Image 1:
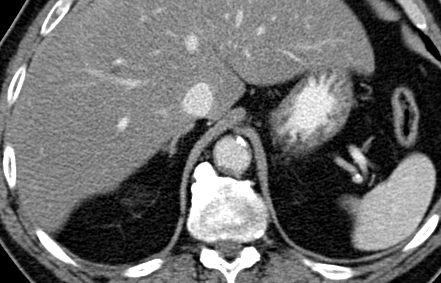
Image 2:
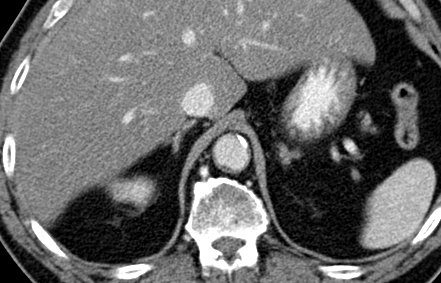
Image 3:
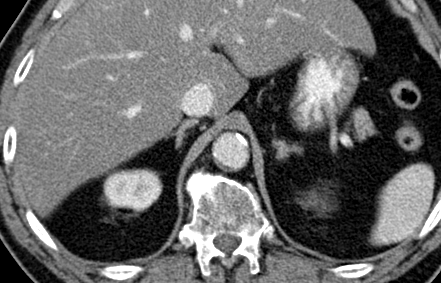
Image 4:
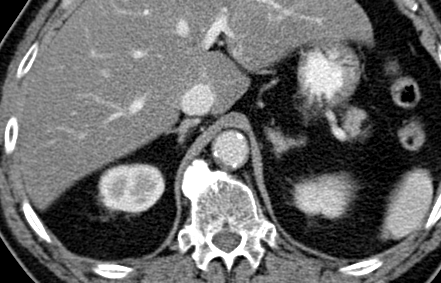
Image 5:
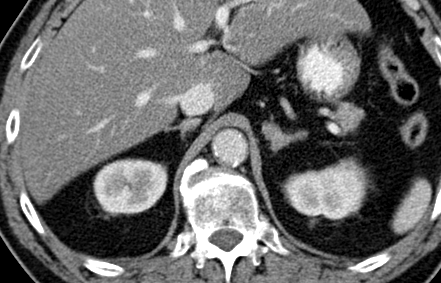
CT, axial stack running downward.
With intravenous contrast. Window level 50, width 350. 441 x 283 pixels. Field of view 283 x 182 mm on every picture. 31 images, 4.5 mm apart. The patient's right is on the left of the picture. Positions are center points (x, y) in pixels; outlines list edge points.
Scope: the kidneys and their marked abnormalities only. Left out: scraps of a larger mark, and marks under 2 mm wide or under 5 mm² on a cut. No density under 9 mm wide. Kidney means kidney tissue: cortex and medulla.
The right kidney comes into view on image 2. The left kidney comes into view on image 4. Image 4: right kidney center (131, 188) and left kidney center (322, 197).
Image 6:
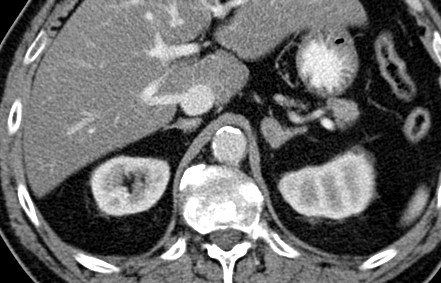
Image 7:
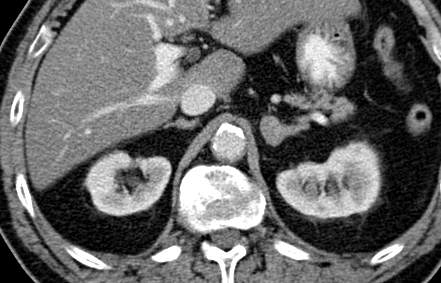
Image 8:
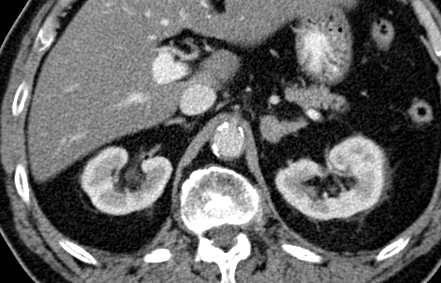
Image 6: right kidney center (129, 186) and left kidney center (326, 185). Focal lesion of the left kidney, anterolateral part, at the junction of the interpolar region and upper pole, 8 mm, on image 6 at center (357, 151).
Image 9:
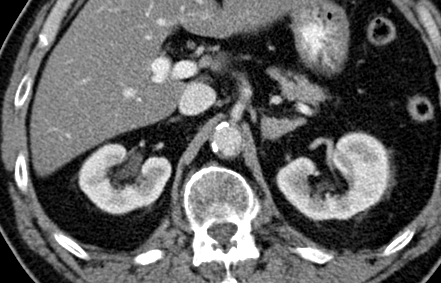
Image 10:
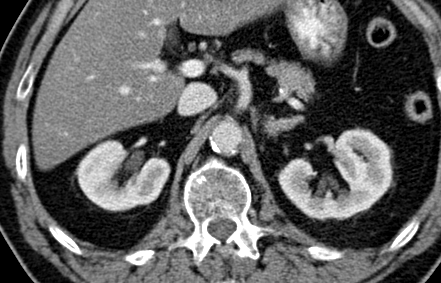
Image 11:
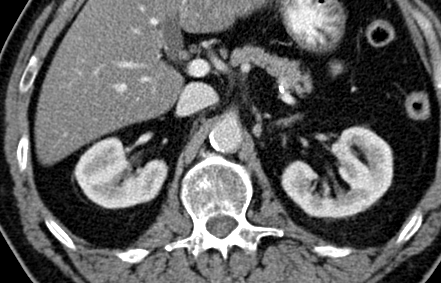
Image 10: right kidney center (123, 177) and left kidney center (334, 174). No focal lesion is marked on images 9 to 11.
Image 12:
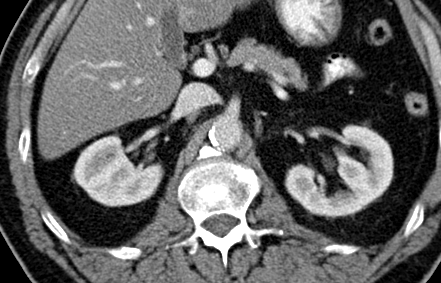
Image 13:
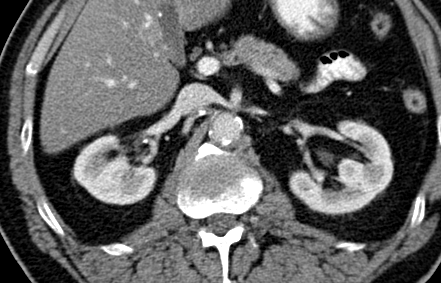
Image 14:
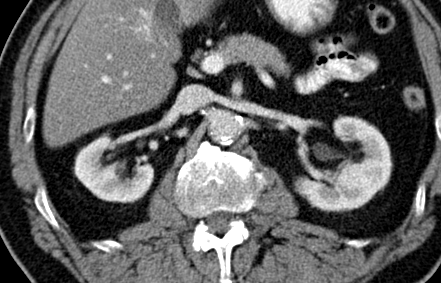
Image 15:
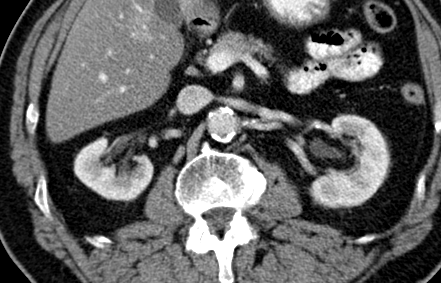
Image 14: right kidney center (114, 169) and left kidney center (344, 163).
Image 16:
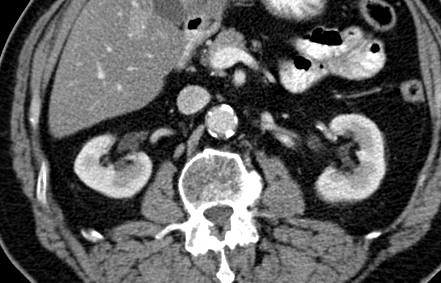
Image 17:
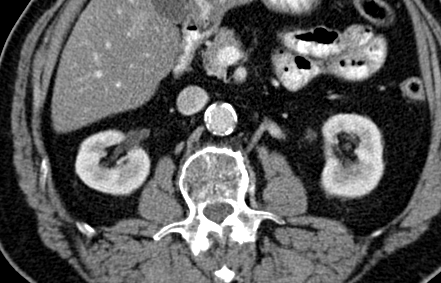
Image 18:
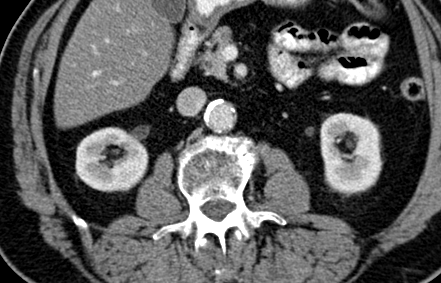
Image 18: right kidney center (112, 159) and left kidney center (350, 153). Images 16 to 18: no focal lesion recorded.
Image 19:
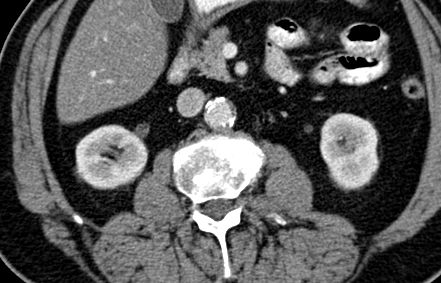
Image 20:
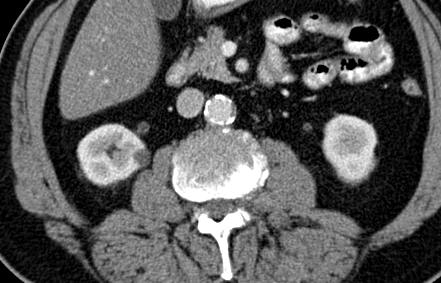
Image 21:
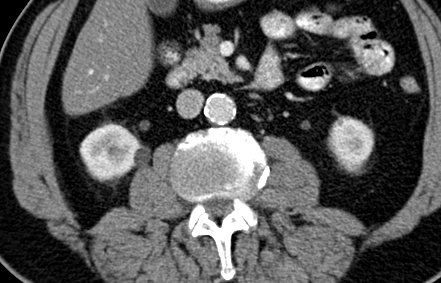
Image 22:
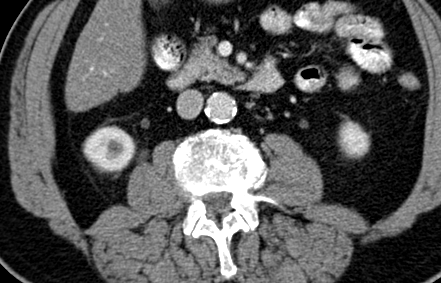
On image 19, right kidney center (111, 156) and left kidney center (349, 150). Focal lesion of the left kidney, seen on image 21, center (340, 123); smaller than 5 mm in this plane. The right kidney has a focal lesion of 15 mm, medial lower pole, on images 20 to 22, widest on image 21 at center (143, 158); average density 5 HU, close to water in density. A further focal lesion on the right goes on past image 22. The left kidney ends on image 22.
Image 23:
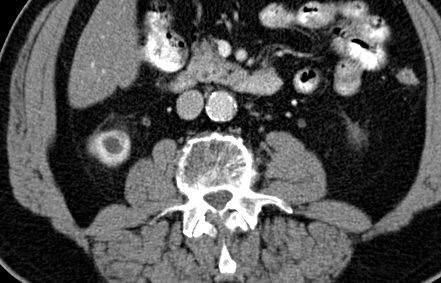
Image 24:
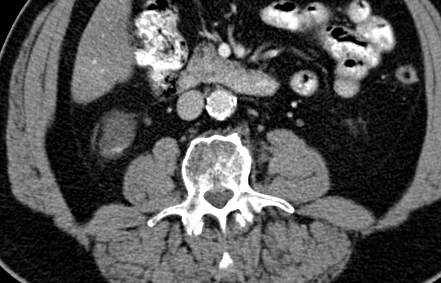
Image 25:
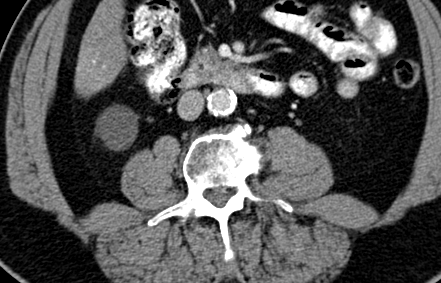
The right kidney shows a focal lesion that goes on past image 25. The right kidney ends on image 23.
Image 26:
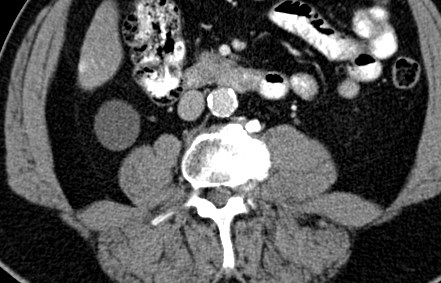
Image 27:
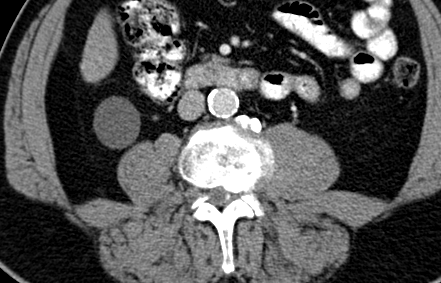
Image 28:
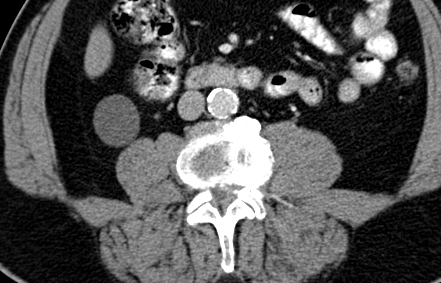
The right kidney shows a focal lesion that goes on past image 28.
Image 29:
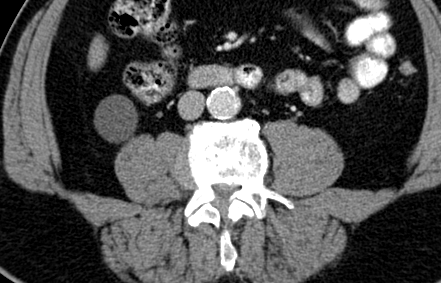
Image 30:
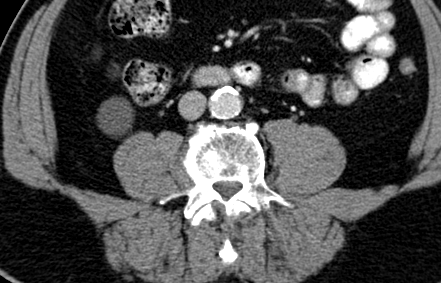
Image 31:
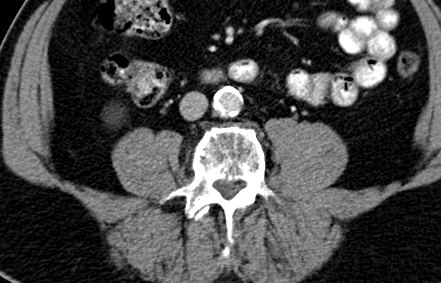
The right kidney has a focal lesion of 34 mm, lower pole, seen from image 22 to 31; on image 27 it is at center (117, 123); attenuation near 15 HU, close to water in density.
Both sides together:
The right kidney measures about 11 cm from pole to pole (tissue volume about 110 mL), with two marked focal lesions.
The left kidney measures about 10.5 cm from pole to pole (tissue volume about 130 mL), with two marked focal lesions seen on these images.